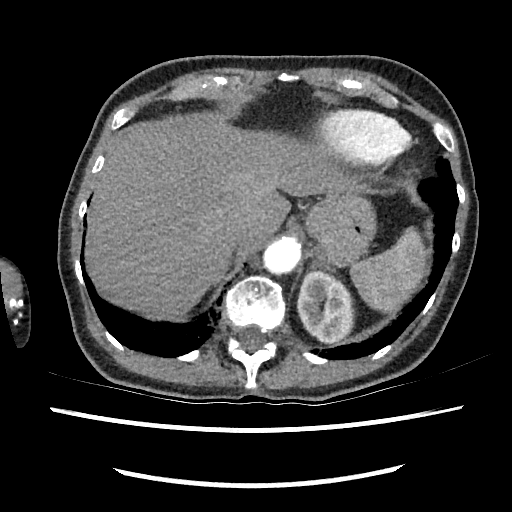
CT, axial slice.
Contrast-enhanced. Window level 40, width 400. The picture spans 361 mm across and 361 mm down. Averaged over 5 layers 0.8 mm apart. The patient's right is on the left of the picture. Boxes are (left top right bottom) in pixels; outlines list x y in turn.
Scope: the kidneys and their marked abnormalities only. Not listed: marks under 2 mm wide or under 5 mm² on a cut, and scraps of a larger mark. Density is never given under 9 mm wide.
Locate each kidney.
No right kidney on this image. The left renal parenchyma is at (296 270 355 345), cut through its upper pole.
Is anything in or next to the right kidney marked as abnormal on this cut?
No.
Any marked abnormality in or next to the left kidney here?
No. The left kidney shows no marked focal lesion here.